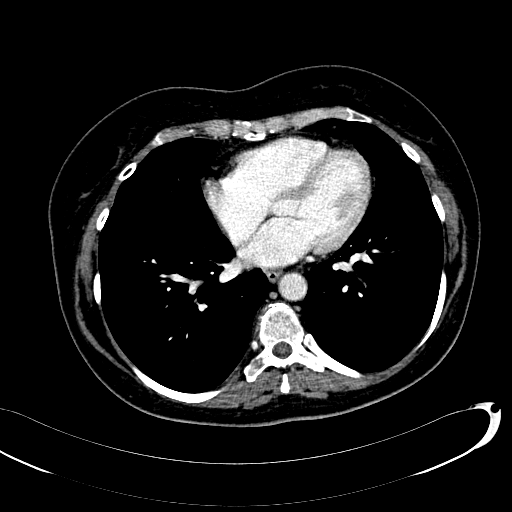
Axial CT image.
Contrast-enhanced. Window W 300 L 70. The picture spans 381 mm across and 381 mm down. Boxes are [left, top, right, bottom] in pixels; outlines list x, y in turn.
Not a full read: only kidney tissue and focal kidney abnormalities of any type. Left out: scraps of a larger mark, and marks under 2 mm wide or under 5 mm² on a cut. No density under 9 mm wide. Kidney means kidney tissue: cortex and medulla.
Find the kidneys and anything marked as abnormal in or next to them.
This slice is about 11 cm above the level of the kidneys and shows no kidney.